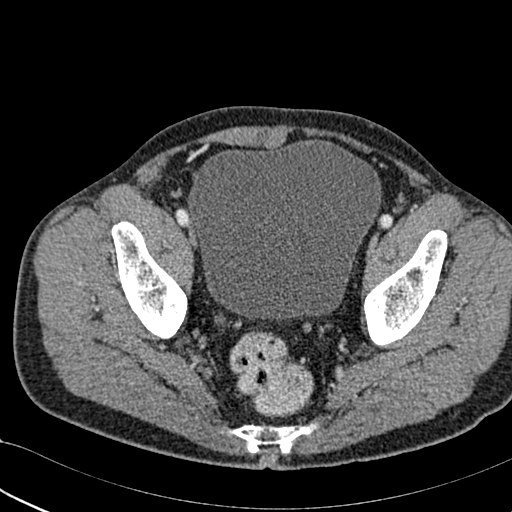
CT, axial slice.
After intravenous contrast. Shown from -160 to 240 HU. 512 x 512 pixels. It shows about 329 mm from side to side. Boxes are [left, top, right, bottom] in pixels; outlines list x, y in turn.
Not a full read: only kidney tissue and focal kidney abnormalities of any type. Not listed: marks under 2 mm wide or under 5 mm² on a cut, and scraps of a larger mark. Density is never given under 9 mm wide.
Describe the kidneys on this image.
No kidney is on this slice, which lies roughly 14 cm below the level of the kidney.